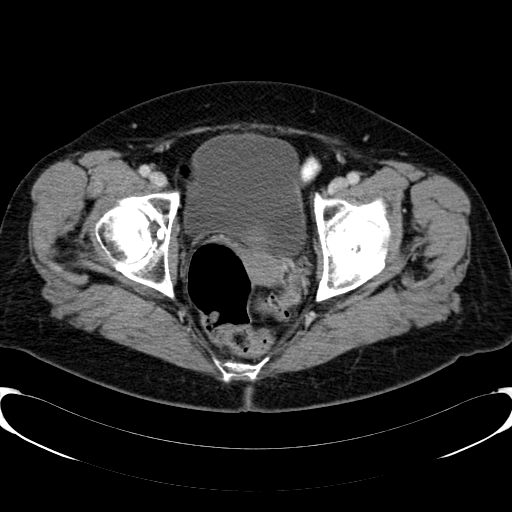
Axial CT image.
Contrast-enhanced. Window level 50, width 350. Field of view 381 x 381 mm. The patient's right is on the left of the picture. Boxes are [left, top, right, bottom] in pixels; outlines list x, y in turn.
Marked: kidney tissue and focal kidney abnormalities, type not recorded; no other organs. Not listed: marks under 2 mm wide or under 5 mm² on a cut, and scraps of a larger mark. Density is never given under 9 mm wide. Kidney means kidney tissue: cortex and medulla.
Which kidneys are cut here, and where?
This slice is about 12 cm below the level of the kidneys and shows no kidney.
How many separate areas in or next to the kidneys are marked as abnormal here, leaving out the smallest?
None.